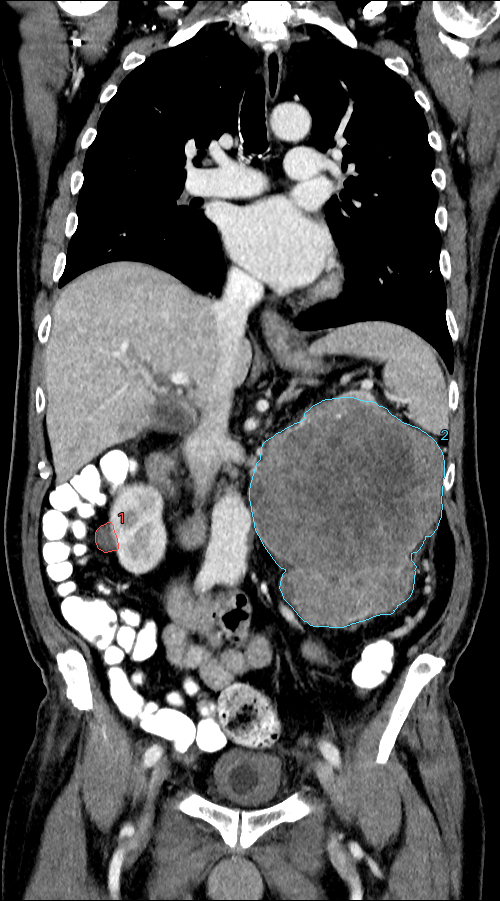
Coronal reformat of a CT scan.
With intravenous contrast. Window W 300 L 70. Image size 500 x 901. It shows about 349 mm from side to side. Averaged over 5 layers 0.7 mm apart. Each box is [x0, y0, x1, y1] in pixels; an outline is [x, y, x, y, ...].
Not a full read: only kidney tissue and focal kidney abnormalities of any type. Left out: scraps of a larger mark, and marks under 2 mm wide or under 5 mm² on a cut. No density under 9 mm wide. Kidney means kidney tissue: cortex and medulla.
Right kidney tissue: outline [136, 484, 142, 484, 150, 489, 155, 490, 161, 496, 161, 522, 166, 537, 165, 548, 161, 561, 149, 573, 142, 575, 135, 575, 122, 566, 119, 560, 119, 555, 115, 549, 117, 547, 116, 541, 112, 533, 111, 526, 109, 524, 110, 512, 115, 500, 123, 490]. Left kidney tissue: outline [349, 391, 370, 392, 376, 398, 378, 405, 376, 406, 374, 404, 362, 403, 350, 399, 343, 399, 342, 400, 335, 400, 334, 398, 340, 393].
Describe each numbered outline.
1. 19 x 16 mm focal lesion of the right kidney, lateral part, attenuation near 40 HU, darker than the nearby kidney tissue (about 155 HU).
2. The left kidney has a focal lesion of 160 x 133 mm, about 55 HU inside, lower than the kidney tissue beside it (about 105 HU).